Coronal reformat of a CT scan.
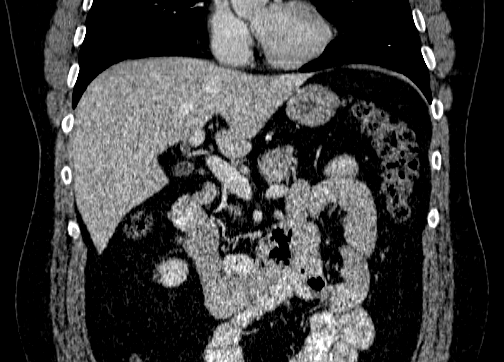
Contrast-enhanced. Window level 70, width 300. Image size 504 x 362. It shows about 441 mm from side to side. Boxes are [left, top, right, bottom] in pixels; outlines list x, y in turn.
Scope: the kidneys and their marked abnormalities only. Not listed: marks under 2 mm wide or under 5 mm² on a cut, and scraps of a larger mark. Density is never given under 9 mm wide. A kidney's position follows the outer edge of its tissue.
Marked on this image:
Right kidney tissue: [156, 259, 189, 290]. No left kidney on this image.
The right kidney has a focal lesion of 11 mm, lateral part, at [151, 270, 165, 280].